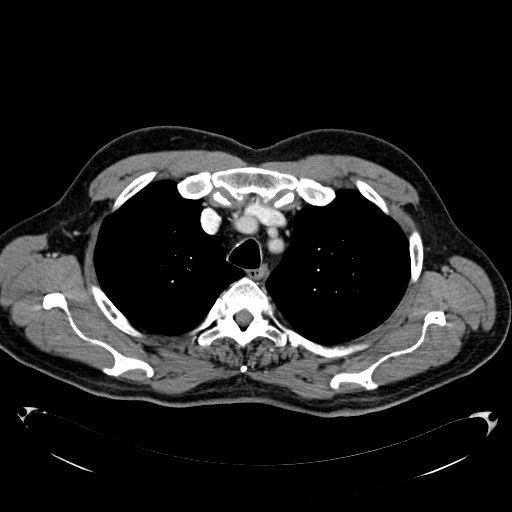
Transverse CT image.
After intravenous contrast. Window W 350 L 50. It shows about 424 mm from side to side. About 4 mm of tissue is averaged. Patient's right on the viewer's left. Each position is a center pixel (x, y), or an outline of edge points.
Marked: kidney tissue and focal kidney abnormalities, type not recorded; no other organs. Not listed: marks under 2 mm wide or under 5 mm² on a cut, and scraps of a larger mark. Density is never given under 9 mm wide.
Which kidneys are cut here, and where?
This slice is about 22 cm above the level of the kidney and shows no kidney.
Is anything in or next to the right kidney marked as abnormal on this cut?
No.
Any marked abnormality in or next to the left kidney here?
No.